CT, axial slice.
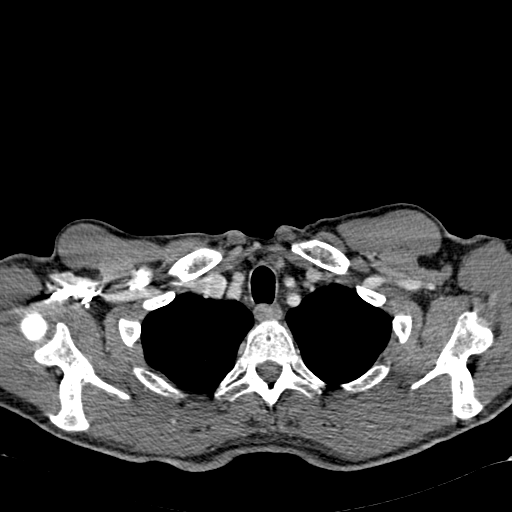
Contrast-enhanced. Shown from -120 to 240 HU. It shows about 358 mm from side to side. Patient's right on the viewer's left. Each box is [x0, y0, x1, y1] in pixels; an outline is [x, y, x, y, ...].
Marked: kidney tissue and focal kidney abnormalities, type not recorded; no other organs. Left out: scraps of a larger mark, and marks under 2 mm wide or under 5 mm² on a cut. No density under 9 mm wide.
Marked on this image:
The slice lies above the level of the kidney, by roughly 25 cm; no kidney tissue is cut.